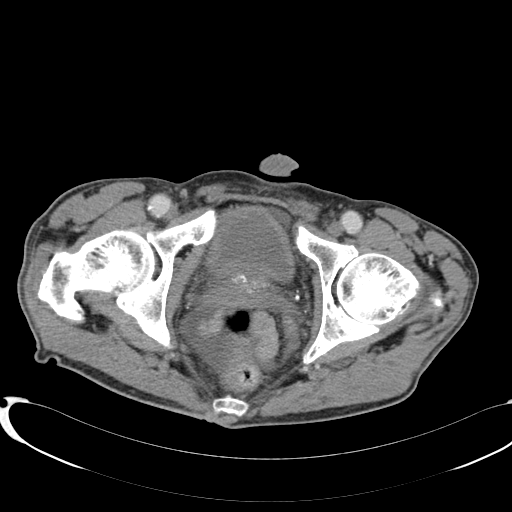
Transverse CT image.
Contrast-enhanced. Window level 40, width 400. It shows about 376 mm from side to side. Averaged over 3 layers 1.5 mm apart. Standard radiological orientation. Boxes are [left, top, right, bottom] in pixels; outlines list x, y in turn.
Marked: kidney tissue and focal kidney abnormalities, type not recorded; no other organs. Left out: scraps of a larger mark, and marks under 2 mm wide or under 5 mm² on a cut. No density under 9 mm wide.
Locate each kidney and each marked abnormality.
This slice is about 19 cm below the level of the kidneys and shows no kidney.